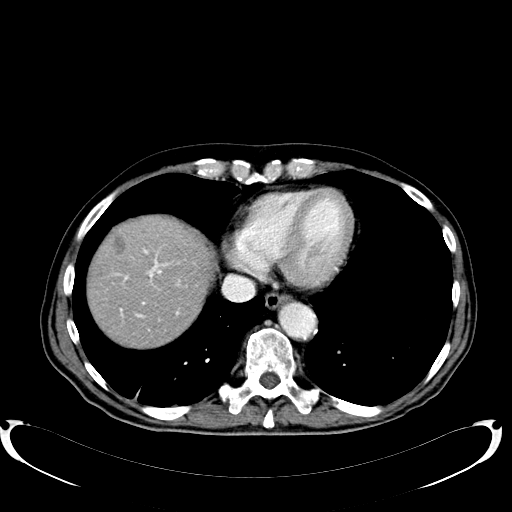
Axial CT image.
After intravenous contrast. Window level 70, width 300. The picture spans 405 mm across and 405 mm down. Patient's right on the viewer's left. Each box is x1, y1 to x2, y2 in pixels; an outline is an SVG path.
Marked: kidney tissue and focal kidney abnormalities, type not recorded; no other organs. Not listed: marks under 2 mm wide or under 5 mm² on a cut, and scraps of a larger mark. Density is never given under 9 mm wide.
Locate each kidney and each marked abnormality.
The slice lies above the level of the kidney, by about 9 cm; no kidney tissue is cut.